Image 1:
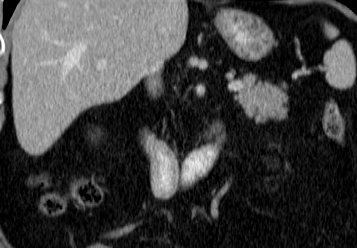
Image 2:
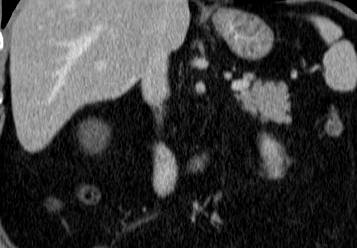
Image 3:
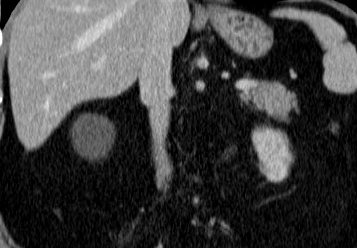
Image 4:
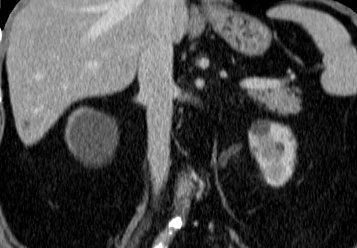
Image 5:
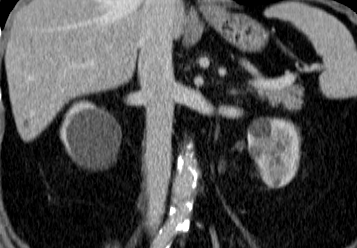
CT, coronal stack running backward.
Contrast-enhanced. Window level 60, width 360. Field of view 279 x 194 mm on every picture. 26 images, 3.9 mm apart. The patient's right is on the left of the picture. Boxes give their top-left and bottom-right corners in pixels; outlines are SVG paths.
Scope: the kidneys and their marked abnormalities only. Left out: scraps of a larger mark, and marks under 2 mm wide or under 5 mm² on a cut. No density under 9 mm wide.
Left kidney: first seen on image 2. Right kidney: first seen on image 5. Focal abnormality of the left kidney, anterior lower pole, 9 x 6 mm, seen on image 4, x1=274 y1=141 x2=285 y2=153. The right kidney shows a focal abnormality that goes on past image 5. Another focal abnormality on the left continues beyond image 5.
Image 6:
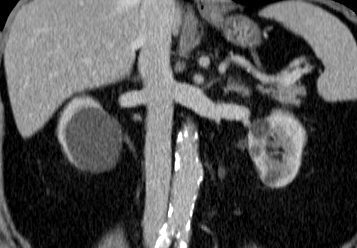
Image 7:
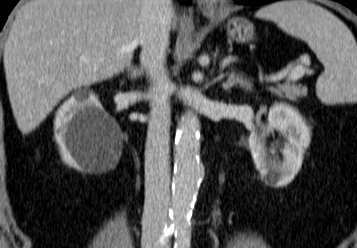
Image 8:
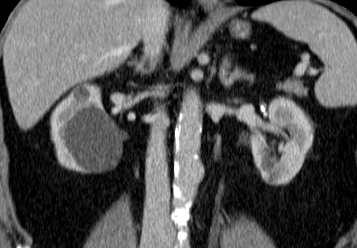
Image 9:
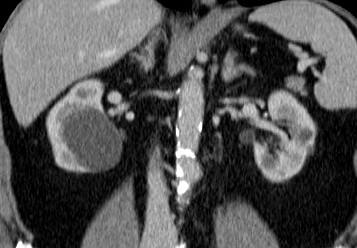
Image 7: right kidney outline M91 94H95L97 96V99L102 104L103 109L98 106H84L71 118L65 130V147L71 152L77 164L80 167L79 170L66 165L63 159L56 140V135L62 131V129L60 127L55 129V118L58 110L67 99L70 97H74L78 103H82L87 101L90 98Z and left kidney outline M275 104H286L296 109L307 123L310 131L308 146L299 173L288 186L280 188H277V184L281 177V174L270 171L266 173L262 178L254 164L249 145L250 135L252 133L259 138H267V150L278 162L282 160V142L276 136L269 135L265 132L267 115L271 107Z. 12 x 11 mm focal abnormality of the left kidney, anteromedial lower pole, seen from image 4 to 6; on image 5 it is at x1=248 y1=145 x2=263 y2=160; average density 30 HU, darker than the nearby kidney tissue (about 75 HU). The left kidney has a focal abnormality of 20 x 17 mm, anteromedial part, at the junction of the lower pole and mid portion, seen from image 3 to 7; on image 5 it is at x1=247 y1=116 x2=273 y2=139; mean about 5 HU, near water density, lower than the kidney tissue beside it (about 80 HU). 7 x 5 mm focal abnormality of the right kidney, anterior lower pole, on images 6 to 7, widest on image 7 at x1=54 y1=126 x2=63 y2=135. 15 x 13 mm focal abnormality of the left kidney, lower pole, seen from image 5 to 8; on image 7 it is at x1=262 y1=170 x2=282 y2=187; attenuation near 5 HU, close to water in density. Focal abnormality of the left kidney, medial lower pole, 11 x 10 mm, seen from image 7 to 9; on image 8 it is at x1=261 y1=156 x2=275 y2=172; about 20 HU inside, lower than the kidney tissue beside it (about 85 HU). 14 x 14 mm focal abnormality of the right kidney, anterior mid portion, seen from image 6 to 9; on image 7 it is at x1=72 y1=85 x2=92 y2=105; mean about 20 HU, darker than the nearby kidney tissue (about 85 HU). A further focal abnormality on the right goes on past image 9. Another focal abnormality on the left continues beyond image 9.
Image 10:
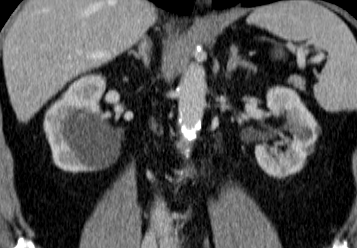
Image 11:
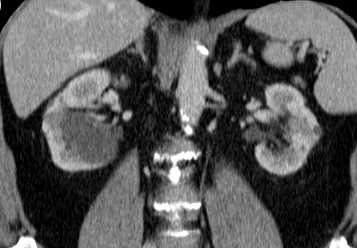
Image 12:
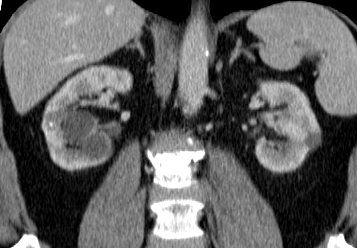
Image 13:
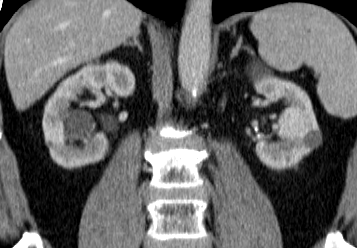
On image 10, right kidney outline M89 75L99 76L104 81L103 92L100 97L101 113L93 112L83 115L79 112H75L61 122V127L68 146L84 163L95 170L86 171L82 173H70L57 165L52 158V150L49 143V137L44 129V119L48 110L55 102L57 100H62L64 98L65 92L70 85L75 81Z and left kidney x1=254 y1=85 x2=319 y2=181. Focal abnormality of the left kidney, lateral part, at the junction of the lower pole and mid portion, 9 x 5 mm, on images 9 to 10, widest on image 10 at x1=306 y1=143 x2=317 y2=155. Focal abnormality of the right kidney, anterolateral mid portion, 5 x 3 mm, on image 10 at x1=58 y1=93 x2=66 y2=101. 5 x 4 mm focal abnormality of the left kidney, lateral part, at the junction of the lower pole and mid portion, on image 11 at x1=300 y1=145 x2=307 y2=154. 6 x 4 mm focal abnormality of the right kidney, anterolateral lower pole, seen from image 10 to 11; on image 11 it is at x1=42 y1=131 x2=50 y2=140. Focal abnormality of the right kidney, anterolateral part, at the junction of the lower pole and mid portion, 7 x 6 mm, seen from image 10 to 11; on image 11 it is at x1=46 y1=99 x2=56 y2=108. 5 x 5 mm focal abnormality of the right kidney, lateral lower pole, seen on image 13, x1=46 y1=140 x2=54 y2=148. Another focal abnormality on the right continues beyond image 13. Another focal abnormality on the left continues beyond image 13.
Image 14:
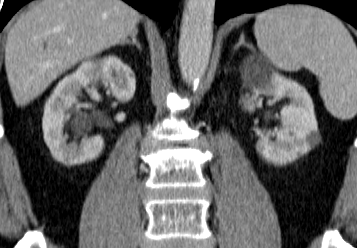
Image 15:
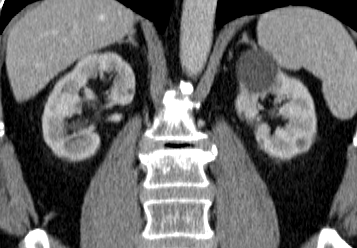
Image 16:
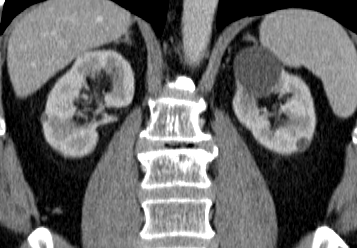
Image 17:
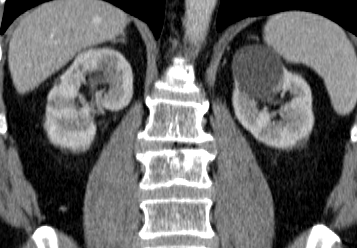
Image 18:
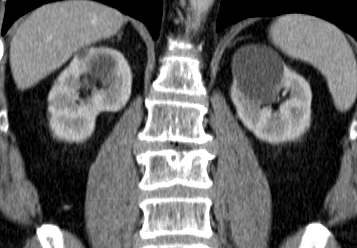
Image 16: right kidney x1=40 y1=50 x2=137 y2=159 and left kidney outline M282 67L305 83L311 93L316 114V128L312 138L309 139L306 136L300 137L296 143V151L288 155L278 154L263 147L236 116L233 105L236 86L239 82L241 89L244 92L251 96L261 97L258 105L259 110L263 111L273 127H275L283 122L286 118V116L282 111L281 106L289 100V96L271 94V90L280 81L282 77Z. 6 x 5 mm focal abnormality of the right kidney, medial upper pole, seen on image 14, x1=129 y1=72 x2=137 y2=80. The right kidney has a focal abnormality of 55 x 46 mm, anteromedial lower pole, seen from image 1 to 14; on image 7 it is at outline M83 106H99L114 119L121 129L123 148L119 161L114 169L102 175L83 174L71 153L65 148V129L67 123L71 117Z; attenuation near 10 HU, close to water in density. 6 x 4 mm focal abnormality of the left kidney, posteromedial mid portion, seen on image 15, x1=259 y1=137 x2=265 y2=147. The left kidney has a focal abnormality of 7 x 6 mm, mid portion, on images 14 to 15, widest on image 14 at x1=288 y1=130 x2=296 y2=136. Left renal focal abnormality, on image 15 at x1=240 y1=113 x2=246 y2=118; smaller than 5 mm in this plane. 8 x 6 mm focal abnormality of the right kidney, medial upper pole, on image 15 at x1=126 y1=86 x2=136 y2=95. Focal abnormality of the right kidney, lateral part, at the junction of the lower pole and mid portion, 7 x 6 mm, on image 16 at x1=39 y1=114 x2=49 y2=124. The left kidney has a focal abnormality of 16 x 14 mm, lateral mid portion, seen from image 9 to 17; on image 13 it is at x1=302 y1=130 x2=323 y2=149; attenuation near 25 HU, lower than the kidney tissue beside it (about 115 HU). The right kidney has a focal abnormality of 8 x 6 mm, lateral mid portion, seen from image 17 to 18; on image 17 it is at x1=53 y1=76 x2=63 y2=89. Focal abnormality of the right kidney, posterolateral part, at the junction of the lower pole and mid portion, 6 x 4 mm, on image 18 at x1=45 y1=110 x2=53 y2=120. Focal abnormality of the right kidney, lateral mid portion, 6 x 5 mm, seen from image 17 to 18; on image 17 it is at x1=47 y1=99 x2=57 y2=107. A further focal abnormality on the right goes on past image 18. Another focal abnormality on the left continues beyond image 18.
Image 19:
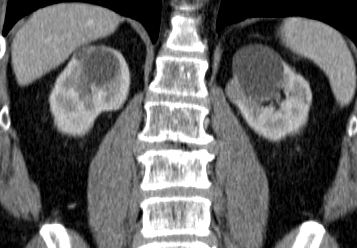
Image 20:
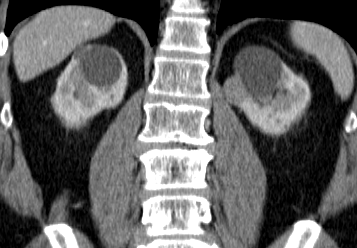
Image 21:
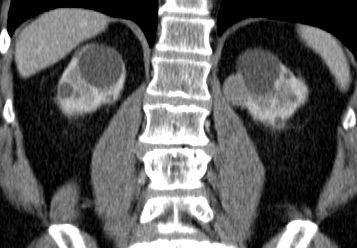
On image 19, right kidney outline M113 50L121 52L129 69V92L123 105L115 111H106L102 113L95 119L89 131L80 137H72L62 132L54 118L50 103L51 94L57 80L72 58L75 57L78 61L83 64L82 70L85 72L83 76L86 79L92 81L94 84L99 86H103L113 82L114 81L112 77H115L121 69L120 64Z and left kidney outline M282 61L307 81L312 92V102H309L307 103L310 106V110L305 125L294 134L279 140H273L259 134L250 127L235 104L238 102L239 99H241L244 96V94H248L257 104L261 103L264 99L275 96L277 94L276 88L285 75Z. The left kidney has a focal abnormality of 5 x 4 mm, posterior part, at the junction of the mid portion and upper pole, on image 20 at x1=283 y1=124 x2=290 y2=133. Focal abnormality of the left kidney, posterolateral upper pole, 7 x 5 mm, seen from image 19 to 20; on image 19 it is at x1=305 y1=101 x2=312 y2=107. The left kidney has a focal abnormality of 8 x 7 mm, posterior upper pole, on image 21 at x1=273 y1=115 x2=283 y2=127. 10 x 6 mm focal abnormality of the right kidney, posteromedial part, at the junction of the mid portion and upper pole, seen on image 21, x1=107 y1=95 x2=114 y2=101. A further focal abnormality on the right goes on past image 21. A further focal abnormality on the left goes on past image 21.
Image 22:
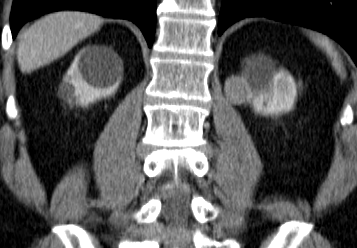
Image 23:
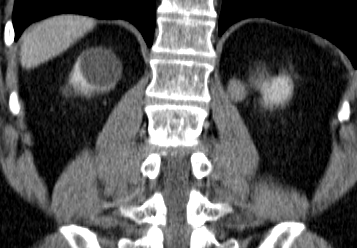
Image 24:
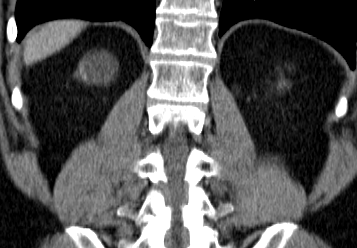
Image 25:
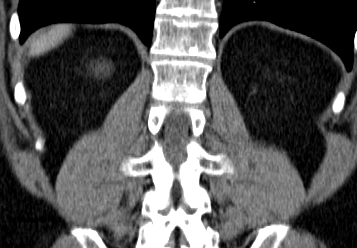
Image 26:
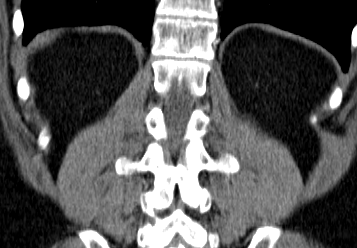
The left kidney has a focal abnormality of 52 x 44 mm, upper pole, seen from image 13 to 23; on image 19 it is at outline M246 44H264L268 46L280 56L284 67L285 76L276 89L277 95L265 99L260 104H256L247 94H245L244 97L238 101L239 103H232L226 94V85L236 77L233 72V57L237 51Z; attenuation near 10 HU, hypodense to the adjacent parenchyma (70 HU). Focal abnormality of the right kidney, posterolateral mid portion, 15 x 15 mm, seen from image 20 to 23; on image 22 it is at x1=56 y1=80 x2=76 y2=101; attenuation near 15 HU, hypodense to the adjacent parenchyma (115 HU). 42 x 35 mm focal abnormality of the right kidney, posterior upper pole, seen from image 17 to 25; on image 21 it is at outline M88 44L109 46L111 48H114L120 54L123 66L120 80L118 83L113 85L107 92H100L96 88L86 84V82L80 76L81 73L77 67L74 50L78 46H86Z; average density 10 HU, lower than the kidney tissue beside it (about 100 HU). Left kidney: last seen on image 23. The right kidney ends on image 23.
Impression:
The right kidney measures about 10.5 cm from pole to pole (tissue volume about 120 mL), with 16 marked focal abnormalities seen on these images.
Left kidney: about 11.5 cm long, about 140 mL of kidney tissue, 15 marked focal abnormalities seen on these images.